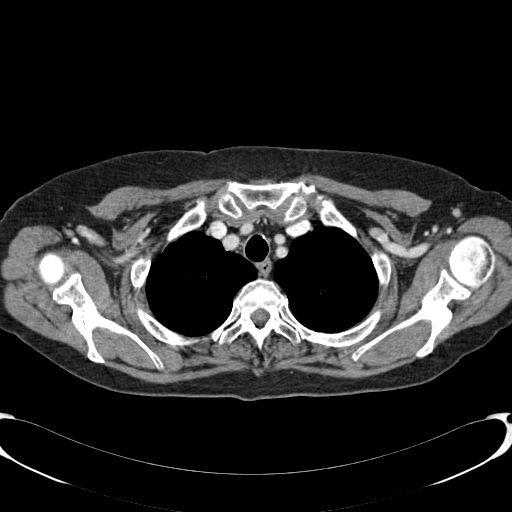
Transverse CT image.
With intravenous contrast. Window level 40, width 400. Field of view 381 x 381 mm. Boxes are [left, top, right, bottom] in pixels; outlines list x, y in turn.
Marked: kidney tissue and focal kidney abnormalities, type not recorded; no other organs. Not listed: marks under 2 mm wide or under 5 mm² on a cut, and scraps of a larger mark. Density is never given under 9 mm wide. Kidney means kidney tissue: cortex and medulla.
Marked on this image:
The slice lies above the level of the kidney, by about 24 cm; no kidney tissue is cut.